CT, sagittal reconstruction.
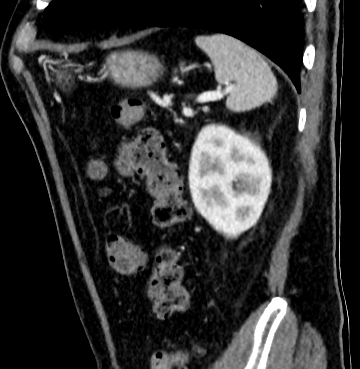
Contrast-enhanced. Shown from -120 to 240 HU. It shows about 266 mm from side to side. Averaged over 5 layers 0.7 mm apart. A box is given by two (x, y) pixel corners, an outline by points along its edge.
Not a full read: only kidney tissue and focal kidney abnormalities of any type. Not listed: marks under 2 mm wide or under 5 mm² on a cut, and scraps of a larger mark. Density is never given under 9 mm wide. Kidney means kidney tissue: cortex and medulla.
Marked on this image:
Left kidney tissue: outline (211, 124) (218, 124) (228, 127) (234, 132) (250, 139) (257, 144) (264, 151) (268, 158) (270, 169) (272, 172) (272, 182) (269, 196) (261, 216) (255, 225) (237, 237) (227, 237) (209, 224) (196, 209) (193, 203) (189, 187) (189, 166) (193, 146) (200, 131) (204, 127).
No abnormality is recorded in the left kidney on this cut.